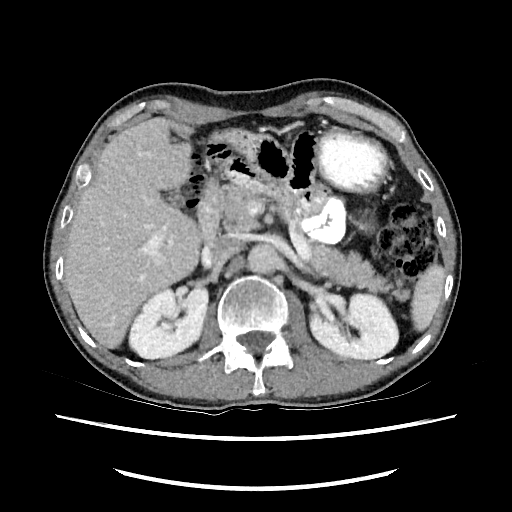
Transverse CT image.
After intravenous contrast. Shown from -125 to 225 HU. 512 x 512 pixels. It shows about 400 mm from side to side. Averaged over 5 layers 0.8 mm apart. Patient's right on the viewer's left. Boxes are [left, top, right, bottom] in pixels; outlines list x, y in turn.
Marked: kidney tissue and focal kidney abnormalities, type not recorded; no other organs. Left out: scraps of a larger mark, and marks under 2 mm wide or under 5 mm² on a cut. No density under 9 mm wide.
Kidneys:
The right renal parenchyma is at [129, 287, 210, 361], cut through its middle third. The left renal parenchyma is at [308, 292, 401, 362], cut through its middle third.
No focal abnormality is marked in either kidney on this image.